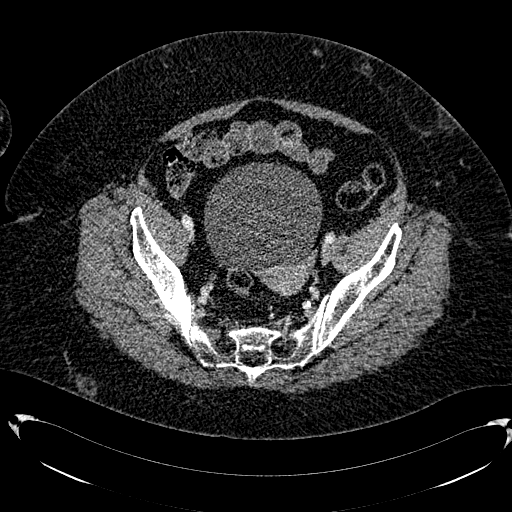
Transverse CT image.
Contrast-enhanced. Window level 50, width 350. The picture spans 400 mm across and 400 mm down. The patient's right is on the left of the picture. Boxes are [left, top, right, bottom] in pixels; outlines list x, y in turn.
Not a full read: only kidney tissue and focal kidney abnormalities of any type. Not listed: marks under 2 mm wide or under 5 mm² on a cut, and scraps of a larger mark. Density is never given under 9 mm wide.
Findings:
No kidney is on this slice, which lies about 8 cm below the level of the kidneys.